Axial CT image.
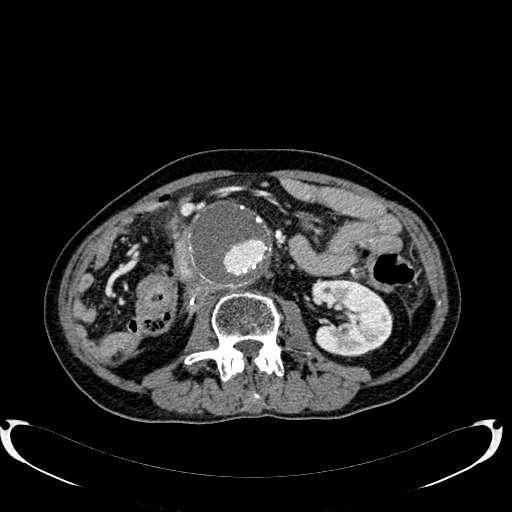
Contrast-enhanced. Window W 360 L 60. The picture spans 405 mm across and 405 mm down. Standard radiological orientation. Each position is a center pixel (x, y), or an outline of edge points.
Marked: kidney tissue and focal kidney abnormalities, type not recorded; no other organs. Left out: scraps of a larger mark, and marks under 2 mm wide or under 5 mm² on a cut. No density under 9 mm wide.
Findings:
The right renal fossa holds no kidney. Left kidney tissue: outline (336, 280) (350, 281) (362, 284) (363, 286) (369, 288) (371, 291) (377, 293) (386, 303) (392, 316) (392, 331) (386, 343) (380, 346) (379, 348) (369, 351) (368, 353) (362, 355) (348, 357) (347, 355) (330, 353) (329, 351) (321, 348) (317, 344) (316, 332) (320, 327) (334, 325) (339, 329) (342, 330) (344, 328) (344, 324) (347, 324) (348, 322) (354, 322) (357, 325) (360, 321) (357, 313) (350, 311) (343, 303) (339, 303) (338, 301) (323, 301) (316, 299) (312, 296) (312, 288) (314, 287) (315, 283) (319, 281) (330, 282), cut through its mid portion.
No lesion is recorded in the left kidney on this cut.